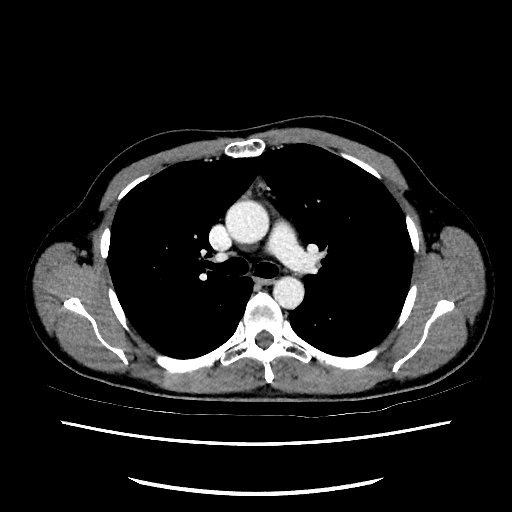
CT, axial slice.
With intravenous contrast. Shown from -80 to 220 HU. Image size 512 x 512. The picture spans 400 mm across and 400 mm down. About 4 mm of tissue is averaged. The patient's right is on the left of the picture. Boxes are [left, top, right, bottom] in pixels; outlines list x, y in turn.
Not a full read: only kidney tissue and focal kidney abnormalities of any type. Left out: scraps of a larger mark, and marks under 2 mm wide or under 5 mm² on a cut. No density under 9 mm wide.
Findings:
The slice lies above the level of the kidneys, by roughly 18 cm; no kidney tissue is cut.